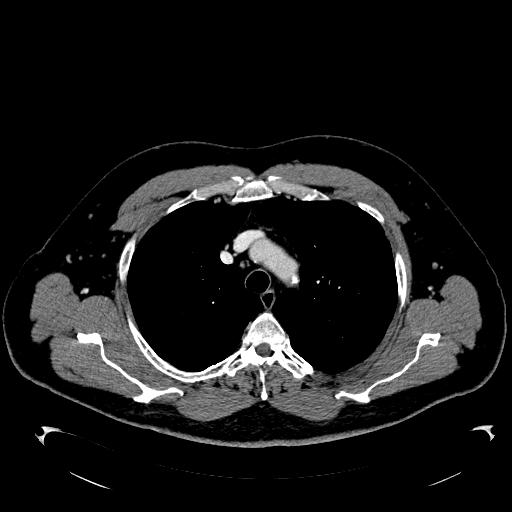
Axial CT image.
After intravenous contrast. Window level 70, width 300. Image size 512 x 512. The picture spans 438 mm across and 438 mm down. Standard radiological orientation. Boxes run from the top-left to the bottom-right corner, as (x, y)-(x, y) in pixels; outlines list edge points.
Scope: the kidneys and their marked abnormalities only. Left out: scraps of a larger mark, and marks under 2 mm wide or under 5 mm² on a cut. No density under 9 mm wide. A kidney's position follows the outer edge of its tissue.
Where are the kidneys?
This slice is roughly 22 cm above the level of the kidneys and shows no kidney.
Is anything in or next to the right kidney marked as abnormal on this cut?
No.
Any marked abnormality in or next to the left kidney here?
No.